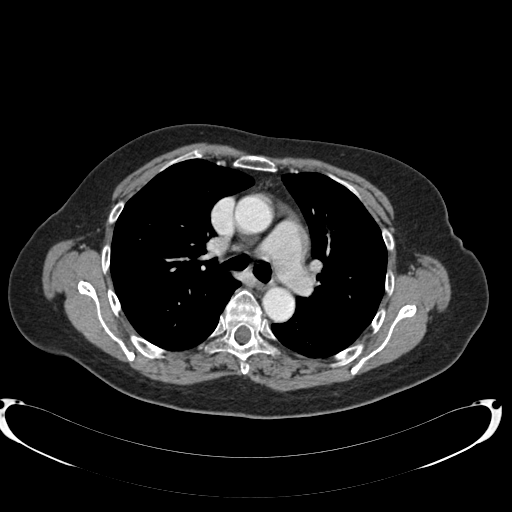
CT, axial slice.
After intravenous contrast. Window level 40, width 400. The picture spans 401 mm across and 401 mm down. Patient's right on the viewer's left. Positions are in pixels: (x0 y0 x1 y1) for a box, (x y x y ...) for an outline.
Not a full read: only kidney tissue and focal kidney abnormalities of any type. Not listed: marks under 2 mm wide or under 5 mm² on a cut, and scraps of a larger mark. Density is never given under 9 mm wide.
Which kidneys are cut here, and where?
No kidney is on this slice, which lies about 15 cm above the level of the kidneys.
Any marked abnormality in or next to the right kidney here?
No.
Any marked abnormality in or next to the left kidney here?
No.